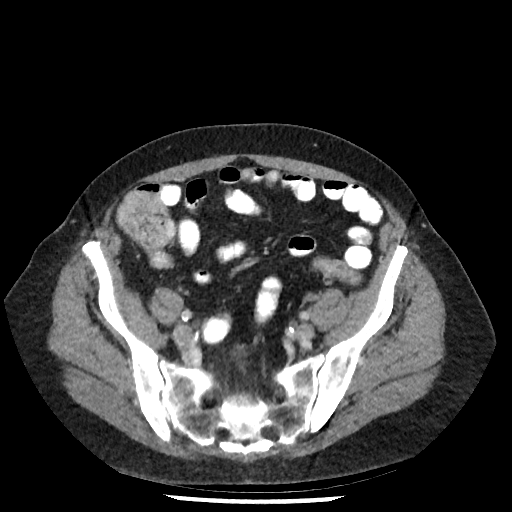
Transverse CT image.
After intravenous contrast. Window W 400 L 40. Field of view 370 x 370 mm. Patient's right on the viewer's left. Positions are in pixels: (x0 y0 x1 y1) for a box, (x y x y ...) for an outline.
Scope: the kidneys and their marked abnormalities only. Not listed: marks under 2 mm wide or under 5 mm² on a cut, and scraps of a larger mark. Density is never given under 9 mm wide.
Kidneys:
This slice is about 6 cm below the level of the kidneys and shows no kidney.